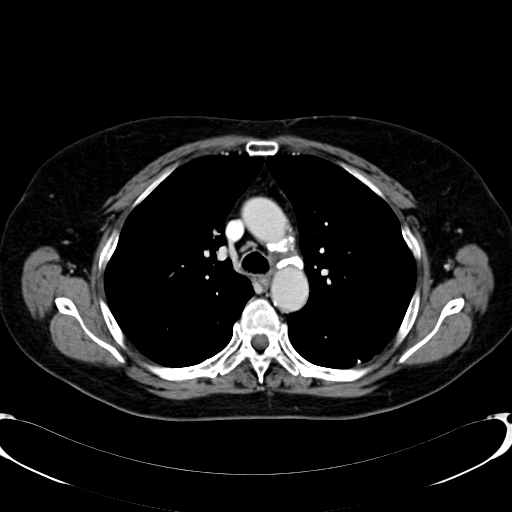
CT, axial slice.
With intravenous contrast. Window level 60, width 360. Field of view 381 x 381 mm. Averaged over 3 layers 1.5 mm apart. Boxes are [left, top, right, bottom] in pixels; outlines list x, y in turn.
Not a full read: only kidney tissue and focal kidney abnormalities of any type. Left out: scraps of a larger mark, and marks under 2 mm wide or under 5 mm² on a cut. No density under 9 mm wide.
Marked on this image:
The slice lies above the level of the kidney, by about 18 cm; no kidney tissue is cut.